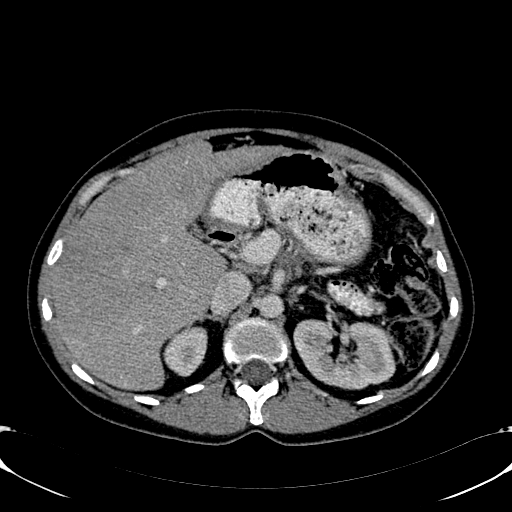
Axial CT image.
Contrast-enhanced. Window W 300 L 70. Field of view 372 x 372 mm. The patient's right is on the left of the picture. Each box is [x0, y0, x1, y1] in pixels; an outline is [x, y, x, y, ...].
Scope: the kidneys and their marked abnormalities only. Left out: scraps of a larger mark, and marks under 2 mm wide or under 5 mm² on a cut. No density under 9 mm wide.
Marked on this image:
Right kidney [162, 325, 210, 379]; the slice crosses its upper pole. Left kidney [291, 319, 397, 392].
No lesion is recorded in either kidney on this cut.